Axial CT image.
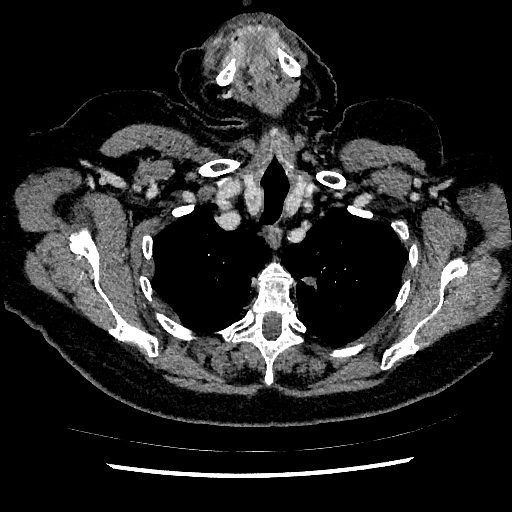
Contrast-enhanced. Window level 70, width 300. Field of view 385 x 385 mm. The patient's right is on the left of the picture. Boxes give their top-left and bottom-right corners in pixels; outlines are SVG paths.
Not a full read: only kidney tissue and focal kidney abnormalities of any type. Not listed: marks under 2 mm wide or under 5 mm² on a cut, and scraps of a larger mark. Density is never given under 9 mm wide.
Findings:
No kidney is on this slice, which lies about 18 cm above the level of the kidneys.